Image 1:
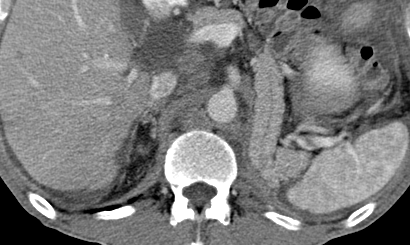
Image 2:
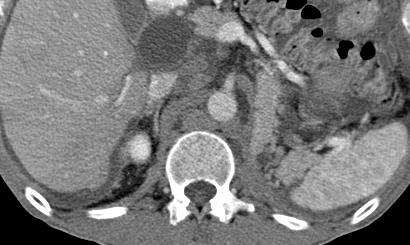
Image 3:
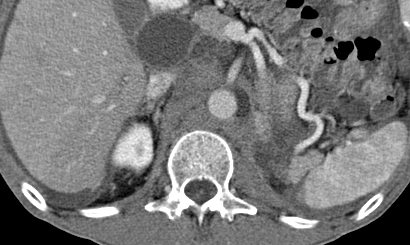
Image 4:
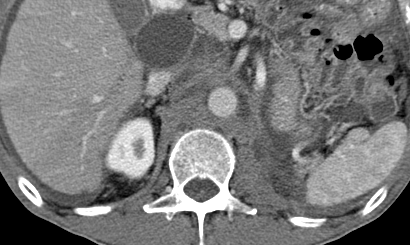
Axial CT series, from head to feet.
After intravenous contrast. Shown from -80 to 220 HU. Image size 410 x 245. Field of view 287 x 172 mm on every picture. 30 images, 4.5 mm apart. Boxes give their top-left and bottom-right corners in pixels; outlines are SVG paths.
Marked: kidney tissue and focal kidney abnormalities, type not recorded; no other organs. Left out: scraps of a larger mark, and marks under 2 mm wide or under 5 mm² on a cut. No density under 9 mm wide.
Right kidney: first seen on image 2. Image 4: right kidney x1=104 y1=116 x2=157 y2=180. No focal abnormality is marked on images 1 to 4.
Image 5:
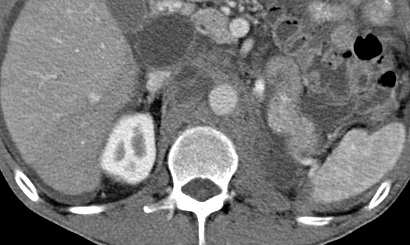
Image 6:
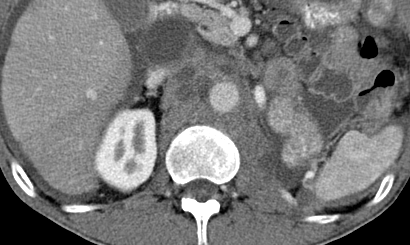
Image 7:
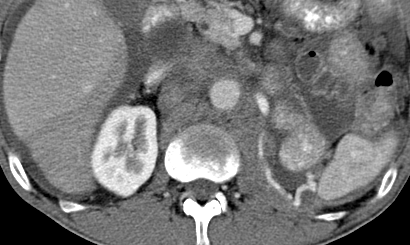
On image 5, right kidney x1=99 y1=112 x2=158 y2=184. No focal abnormality is marked on images 5 to 7.
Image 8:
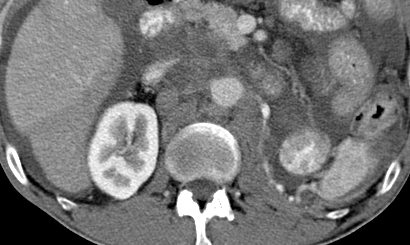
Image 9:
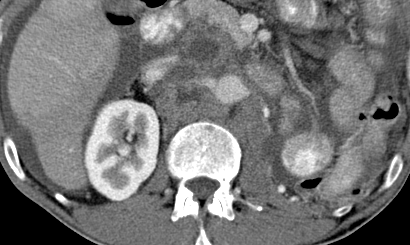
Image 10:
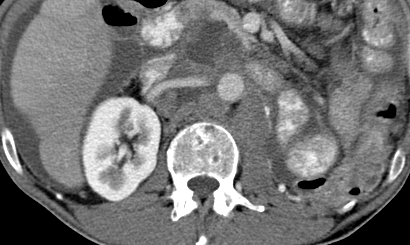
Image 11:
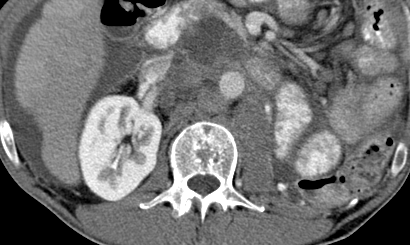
Image 9: right kidney x1=83 y1=99 x2=161 y2=203. No focal abnormality is marked on images 8 to 11.
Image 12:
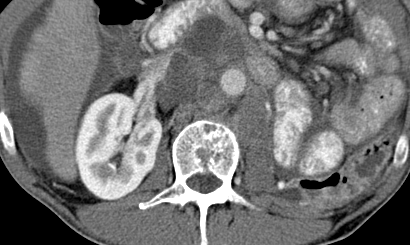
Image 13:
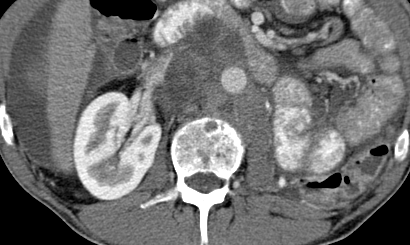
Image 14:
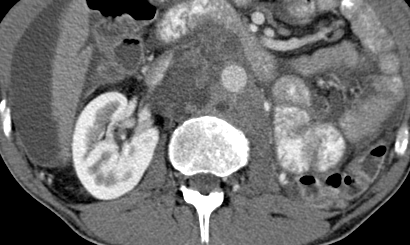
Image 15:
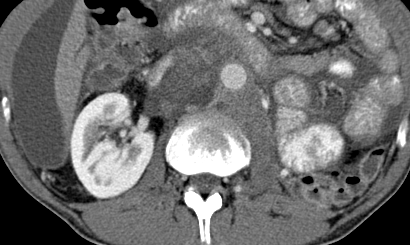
On image 14, right kidney x1=70 y1=90 x2=160 y2=202. No focal abnormality is marked on images 12 to 15.
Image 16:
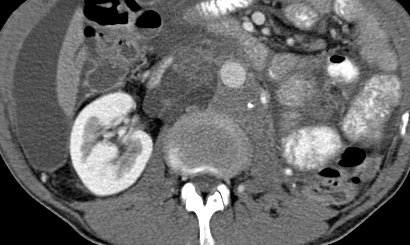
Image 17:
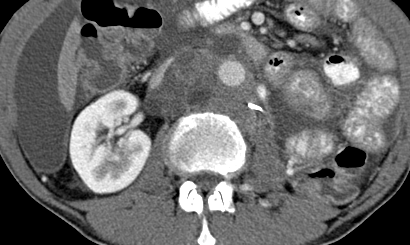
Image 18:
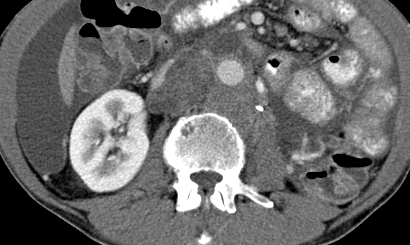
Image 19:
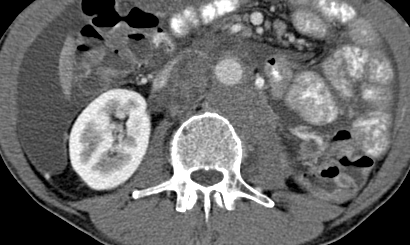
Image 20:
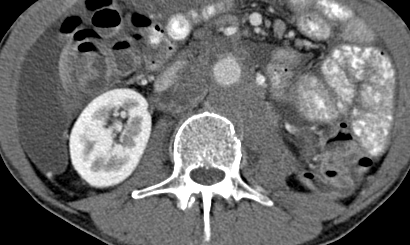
Image 18: right kidney x1=68 y1=88 x2=151 y2=193. No focal abnormality is marked on images 16 to 20.
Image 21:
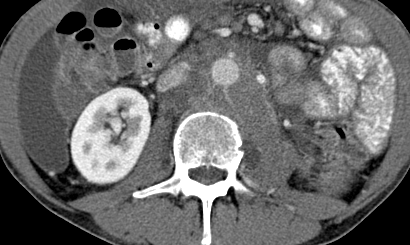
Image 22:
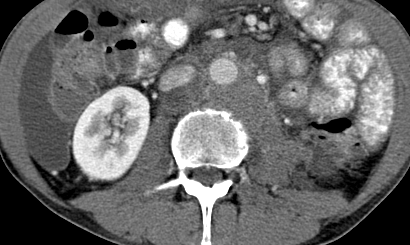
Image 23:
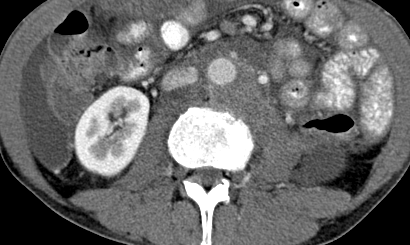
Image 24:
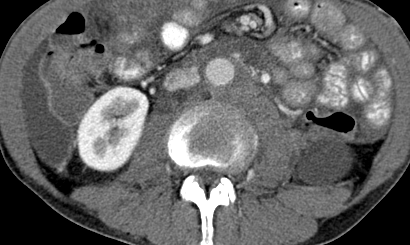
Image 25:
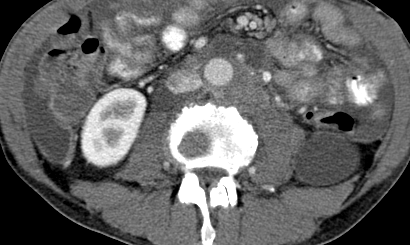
On image 25, right kidney x1=80 y1=86 x2=148 y2=170. No focal abnormality is marked on images 21 to 25.
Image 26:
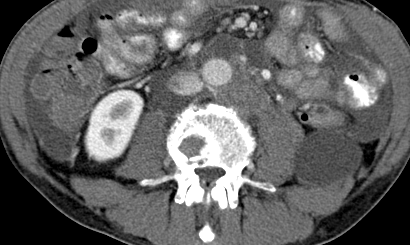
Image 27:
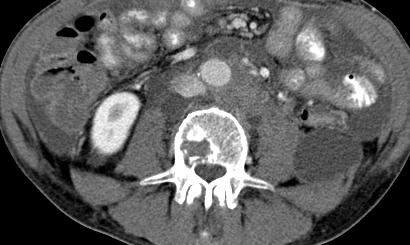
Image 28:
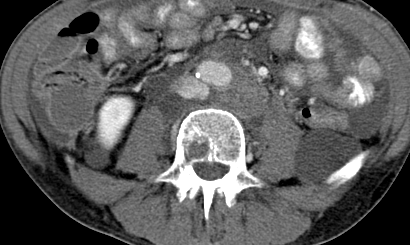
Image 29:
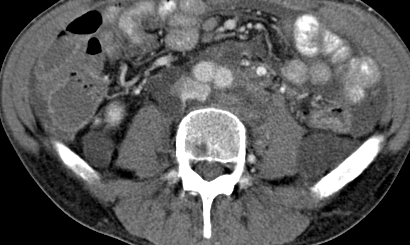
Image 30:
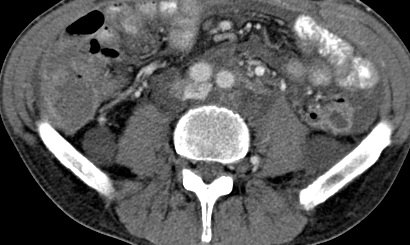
On image 28, right kidney x1=99 y1=95 x2=137 y2=150. No focal abnormality is marked on images 26 to 30. The right kidney ends on image 29.
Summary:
Right kidney: about 13 cm long, about 270 mL of kidney tissue, no marked focal abnormalities.
There is no left kidney.